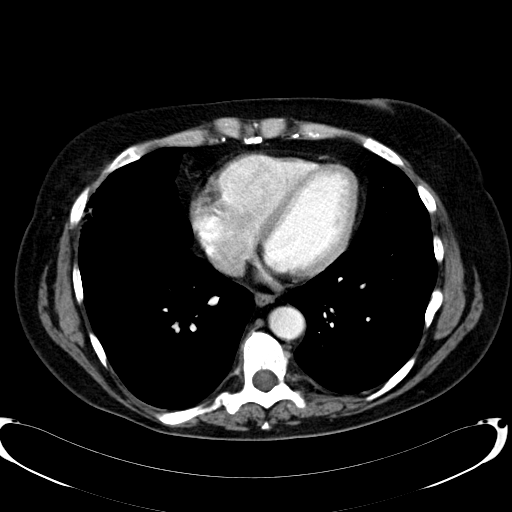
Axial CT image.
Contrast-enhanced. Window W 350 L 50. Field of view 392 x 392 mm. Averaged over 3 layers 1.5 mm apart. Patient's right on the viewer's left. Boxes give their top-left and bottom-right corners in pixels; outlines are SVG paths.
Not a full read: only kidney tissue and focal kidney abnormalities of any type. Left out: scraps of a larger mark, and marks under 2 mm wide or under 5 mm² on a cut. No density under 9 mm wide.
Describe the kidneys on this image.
The slice lies above the level of the kidneys, by about 10 cm; no kidney tissue is cut.